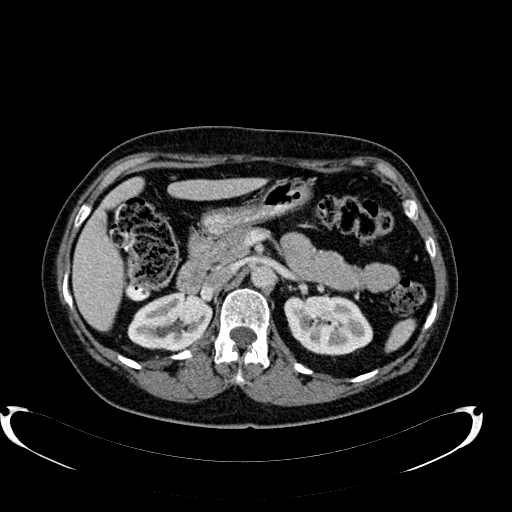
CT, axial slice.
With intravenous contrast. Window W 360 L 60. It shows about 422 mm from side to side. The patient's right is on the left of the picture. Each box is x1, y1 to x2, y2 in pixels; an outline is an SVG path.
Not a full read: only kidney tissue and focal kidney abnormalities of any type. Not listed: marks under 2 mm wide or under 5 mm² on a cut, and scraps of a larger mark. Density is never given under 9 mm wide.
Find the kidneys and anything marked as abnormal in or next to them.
Right kidney tissue: outline M173 294H182L187 298L189 297V295H193L198 297L200 300L204 301L206 305L211 308L212 317L210 323L200 339L191 343L182 350L150 349L147 347L137 345L133 342L131 340L129 330L136 314L149 303L156 301L161 297Z, at the level of its middle third. Left kidney tissue: outline M314 296H328L331 298L341 297L352 301L359 308V310L362 312L371 326L372 339L368 345L356 349L351 353L323 354L309 351L299 341L296 340L292 335L288 320L286 319L284 311L285 302L291 297H298L301 300L304 301L307 298Z.
No focal abnormality is marked in either kidney on this image.